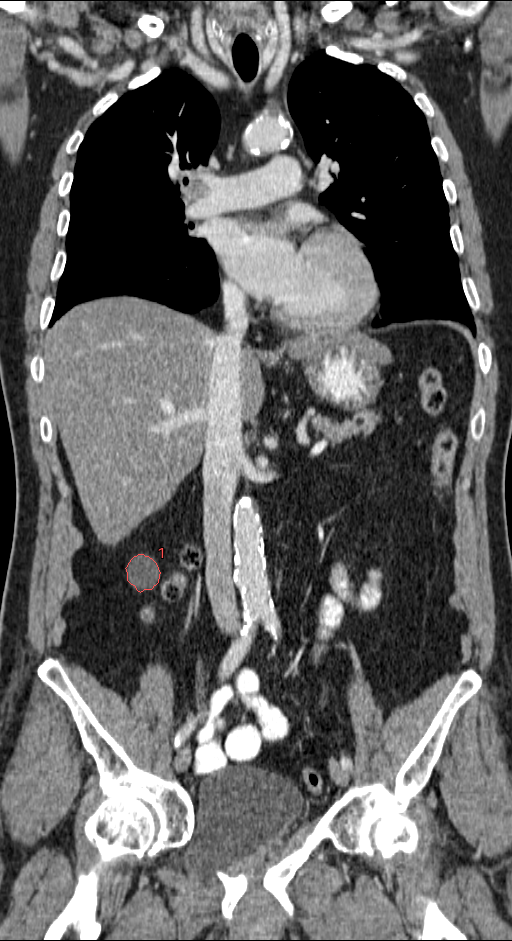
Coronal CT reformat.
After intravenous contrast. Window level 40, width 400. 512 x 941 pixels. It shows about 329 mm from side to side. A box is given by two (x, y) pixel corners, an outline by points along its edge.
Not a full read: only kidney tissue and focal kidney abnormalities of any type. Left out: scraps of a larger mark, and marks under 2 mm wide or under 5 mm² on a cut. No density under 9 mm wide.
On the right, this cut meets only the focal lesion; it joins the kidney tissue on other slices. The left kidney is not seen on this cut.
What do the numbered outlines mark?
1. Focal lesion of the right kidney, 22 x 20 mm, average density 10 HU, near water density.